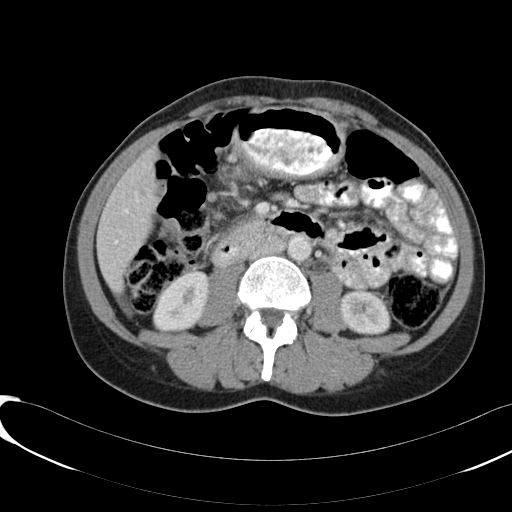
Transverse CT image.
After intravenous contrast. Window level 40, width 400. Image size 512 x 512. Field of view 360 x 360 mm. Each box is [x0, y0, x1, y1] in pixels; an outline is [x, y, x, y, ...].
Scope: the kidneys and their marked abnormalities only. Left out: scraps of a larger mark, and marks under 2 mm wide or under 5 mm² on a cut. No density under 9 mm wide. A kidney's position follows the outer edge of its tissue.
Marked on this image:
Right kidney tissue: [153, 268, 210, 333], at the level of its lower pole. The left renal parenchyma is at [339, 290, 392, 336], cut through its lower pole.
No focal abnormality is marked in the right kidney on this image.